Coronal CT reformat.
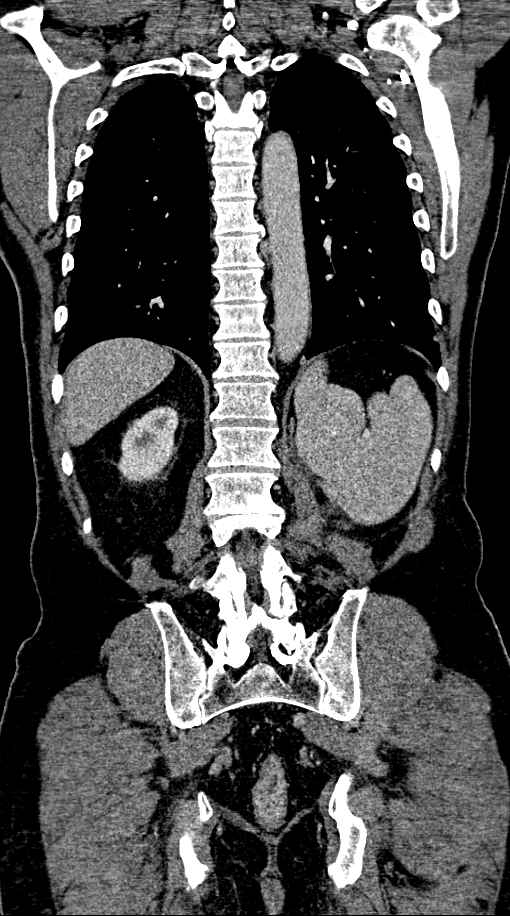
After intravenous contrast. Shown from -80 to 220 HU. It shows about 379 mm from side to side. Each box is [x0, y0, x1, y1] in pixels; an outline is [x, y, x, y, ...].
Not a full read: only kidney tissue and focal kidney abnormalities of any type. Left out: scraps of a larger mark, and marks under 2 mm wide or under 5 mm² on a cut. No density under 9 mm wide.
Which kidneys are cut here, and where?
Right kidney tissue: [117, 404, 181, 484]. The left kidney is not seen on this cut.
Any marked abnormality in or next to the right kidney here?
No. No focal abnormality is marked in the right kidney on this image.
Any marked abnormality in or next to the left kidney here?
No.